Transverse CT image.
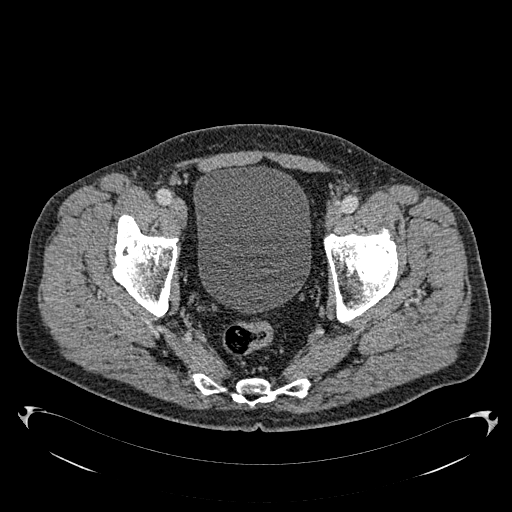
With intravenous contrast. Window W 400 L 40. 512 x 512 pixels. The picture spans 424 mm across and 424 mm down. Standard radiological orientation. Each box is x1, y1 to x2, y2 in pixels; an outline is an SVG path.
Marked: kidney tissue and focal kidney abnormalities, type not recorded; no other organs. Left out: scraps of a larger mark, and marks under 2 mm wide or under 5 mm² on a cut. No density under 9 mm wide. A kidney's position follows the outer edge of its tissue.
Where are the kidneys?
This slice is about 15 cm below the level of the kidney and shows no kidney.
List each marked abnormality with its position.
None.